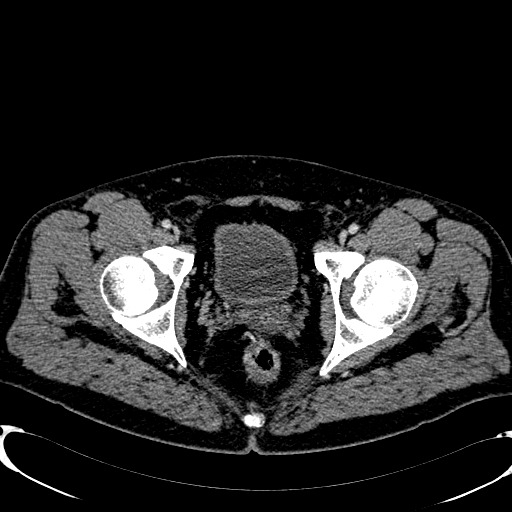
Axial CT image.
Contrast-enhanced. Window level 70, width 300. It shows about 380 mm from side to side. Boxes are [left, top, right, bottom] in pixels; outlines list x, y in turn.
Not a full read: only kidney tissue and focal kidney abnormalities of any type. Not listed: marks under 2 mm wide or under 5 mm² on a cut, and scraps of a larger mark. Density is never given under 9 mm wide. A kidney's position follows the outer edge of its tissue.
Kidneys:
No kidney is on this slice, which lies about 21 cm below the level of the kidneys.